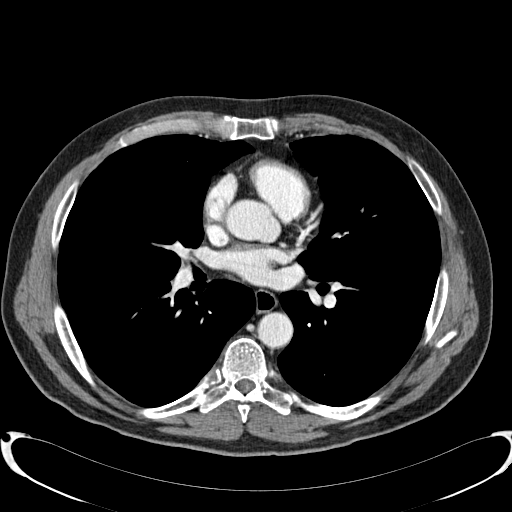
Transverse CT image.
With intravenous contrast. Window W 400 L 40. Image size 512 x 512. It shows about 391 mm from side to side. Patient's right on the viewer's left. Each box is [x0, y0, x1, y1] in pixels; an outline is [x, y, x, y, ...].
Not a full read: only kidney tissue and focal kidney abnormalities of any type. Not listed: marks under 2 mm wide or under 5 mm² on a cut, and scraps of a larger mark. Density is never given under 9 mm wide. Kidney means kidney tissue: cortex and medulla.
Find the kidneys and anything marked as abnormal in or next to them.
No kidney is on this slice, which lies about 15 cm above the level of the kidney.